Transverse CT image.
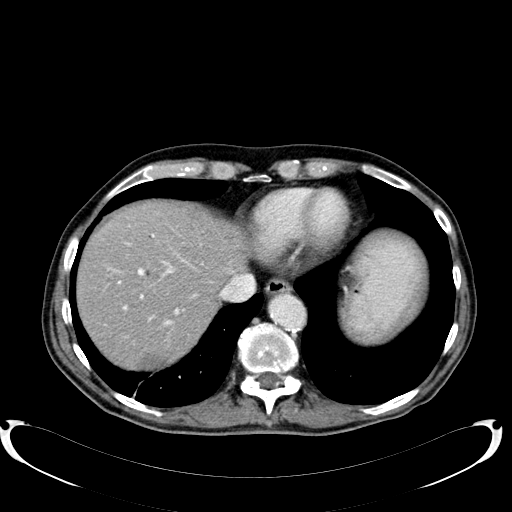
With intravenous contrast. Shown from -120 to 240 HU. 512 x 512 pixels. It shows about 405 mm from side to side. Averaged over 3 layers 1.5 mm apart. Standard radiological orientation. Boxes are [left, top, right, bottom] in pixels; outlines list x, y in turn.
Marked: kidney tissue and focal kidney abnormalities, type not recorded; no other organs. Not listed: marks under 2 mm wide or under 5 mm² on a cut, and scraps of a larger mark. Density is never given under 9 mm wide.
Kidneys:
This slice is about 7 cm above the level of the kidney and shows no kidney.